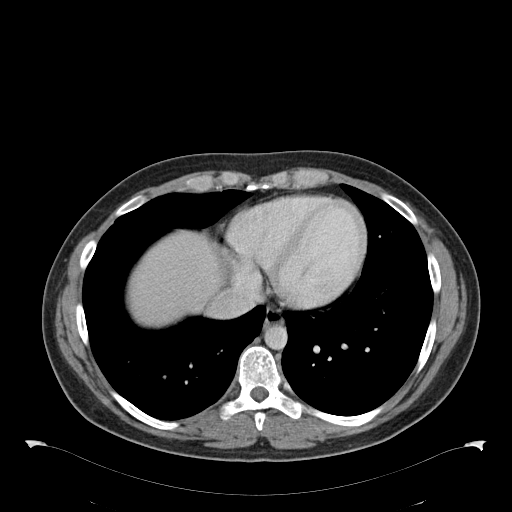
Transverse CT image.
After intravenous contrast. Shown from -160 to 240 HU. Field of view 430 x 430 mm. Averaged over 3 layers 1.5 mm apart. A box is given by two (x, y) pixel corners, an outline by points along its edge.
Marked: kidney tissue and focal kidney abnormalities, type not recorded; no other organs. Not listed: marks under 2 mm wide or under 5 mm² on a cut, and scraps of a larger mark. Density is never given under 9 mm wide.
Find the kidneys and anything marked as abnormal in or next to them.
The slice lies above the level of the kidneys, by about 8 cm; no kidney tissue is cut.